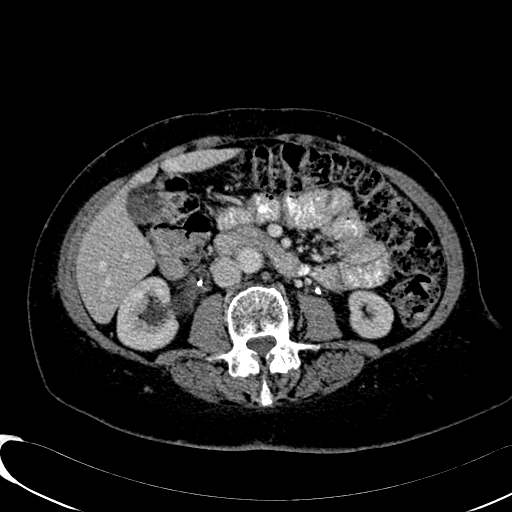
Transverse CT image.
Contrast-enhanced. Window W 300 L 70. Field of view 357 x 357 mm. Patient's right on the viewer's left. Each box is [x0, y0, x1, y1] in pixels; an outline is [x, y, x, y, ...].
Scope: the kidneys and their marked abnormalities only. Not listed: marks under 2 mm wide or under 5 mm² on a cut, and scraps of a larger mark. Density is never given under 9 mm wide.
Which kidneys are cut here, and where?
The right renal parenchyma is at [115, 275, 181, 352]. Left kidney tissue: [348, 289, 396, 340], cut through its lower third.
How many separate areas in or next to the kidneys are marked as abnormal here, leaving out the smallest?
None.
No focal abnormality is recorded in either kidney on this cut.